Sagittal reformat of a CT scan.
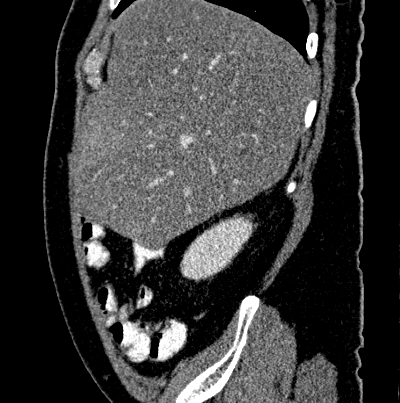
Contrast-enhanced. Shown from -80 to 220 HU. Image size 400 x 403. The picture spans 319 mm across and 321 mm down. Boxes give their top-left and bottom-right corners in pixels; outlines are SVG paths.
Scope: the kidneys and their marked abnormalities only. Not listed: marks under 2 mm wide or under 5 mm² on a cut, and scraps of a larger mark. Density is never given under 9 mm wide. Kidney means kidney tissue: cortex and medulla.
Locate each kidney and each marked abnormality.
The right renal parenchyma is at x1=178 y1=215 x2=254 y2=282.
The right kidney shows no marked focal abnormality here.